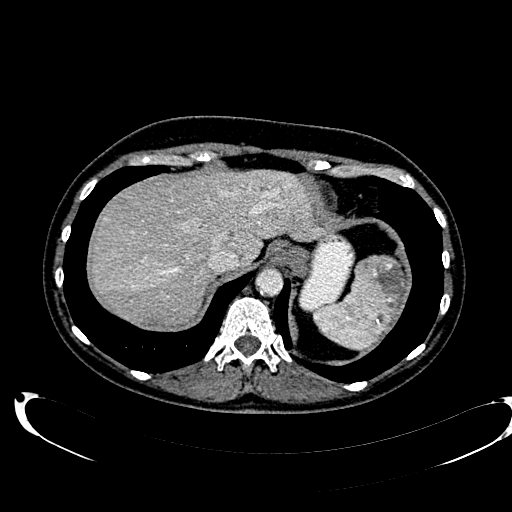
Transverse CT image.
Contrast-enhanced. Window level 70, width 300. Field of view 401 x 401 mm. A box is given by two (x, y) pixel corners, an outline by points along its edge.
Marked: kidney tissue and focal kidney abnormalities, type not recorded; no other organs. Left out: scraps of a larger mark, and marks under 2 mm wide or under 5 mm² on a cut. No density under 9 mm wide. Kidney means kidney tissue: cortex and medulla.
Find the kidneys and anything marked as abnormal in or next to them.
The slice lies above the level of the kidneys, by roughly 3 cm; no kidney tissue is cut.